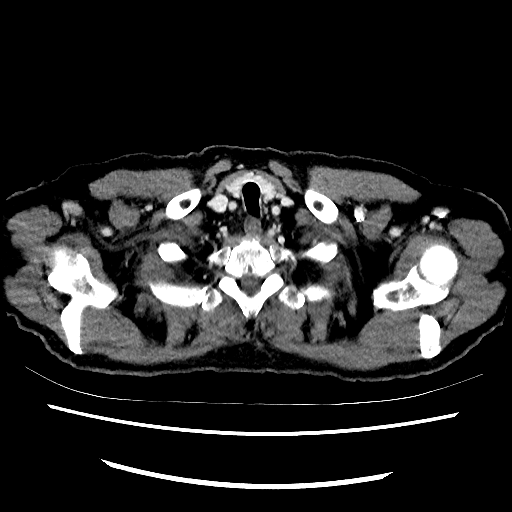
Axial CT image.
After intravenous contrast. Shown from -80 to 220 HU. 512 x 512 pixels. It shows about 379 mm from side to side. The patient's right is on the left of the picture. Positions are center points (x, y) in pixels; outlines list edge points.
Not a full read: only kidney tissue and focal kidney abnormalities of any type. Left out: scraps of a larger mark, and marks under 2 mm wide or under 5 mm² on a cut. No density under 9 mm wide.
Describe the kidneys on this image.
No kidney is on this slice, which lies about 28 cm above the level of the kidneys.